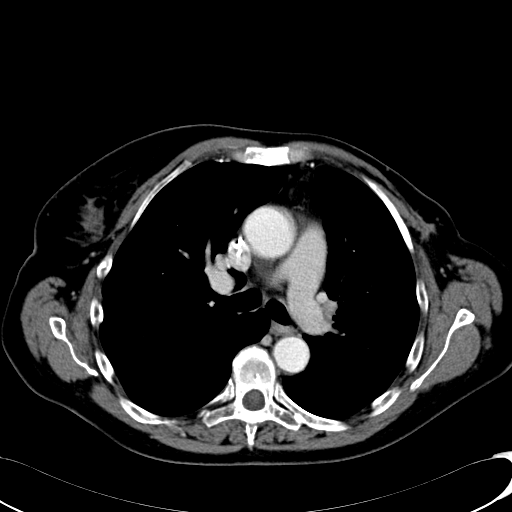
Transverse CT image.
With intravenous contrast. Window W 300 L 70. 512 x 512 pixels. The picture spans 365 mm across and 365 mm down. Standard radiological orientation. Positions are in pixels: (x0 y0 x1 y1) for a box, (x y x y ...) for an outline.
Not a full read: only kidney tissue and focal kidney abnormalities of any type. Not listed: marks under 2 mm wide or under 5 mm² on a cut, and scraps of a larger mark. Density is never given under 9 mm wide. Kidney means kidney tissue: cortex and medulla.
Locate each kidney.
No kidney is on this slice, which lies roughly 13 cm above the level of the kidneys.
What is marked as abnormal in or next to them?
None.